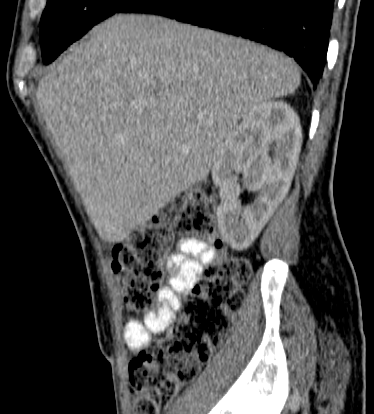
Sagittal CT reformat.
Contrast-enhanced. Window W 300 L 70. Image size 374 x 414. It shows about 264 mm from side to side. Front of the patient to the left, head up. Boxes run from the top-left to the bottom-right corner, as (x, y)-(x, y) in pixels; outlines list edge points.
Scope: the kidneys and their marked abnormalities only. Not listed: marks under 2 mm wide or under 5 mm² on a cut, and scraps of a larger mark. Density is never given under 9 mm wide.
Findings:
Right kidney tissue: (210, 100)-(304, 252).